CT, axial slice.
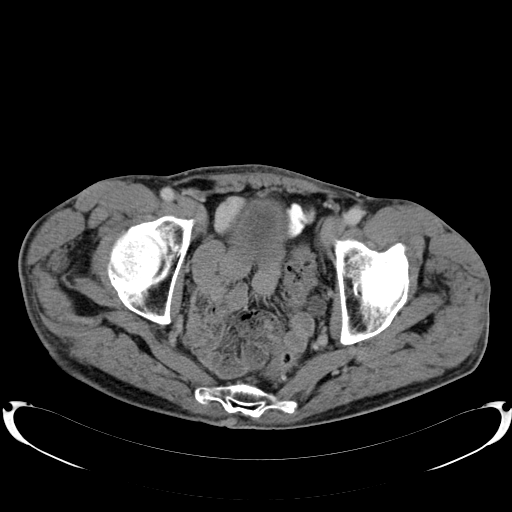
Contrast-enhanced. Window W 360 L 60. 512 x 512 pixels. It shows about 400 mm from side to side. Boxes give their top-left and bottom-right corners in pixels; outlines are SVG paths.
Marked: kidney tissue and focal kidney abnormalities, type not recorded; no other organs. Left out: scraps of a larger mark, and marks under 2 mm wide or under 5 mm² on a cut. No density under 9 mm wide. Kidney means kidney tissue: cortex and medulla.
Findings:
This slice is roughly 12 cm below the level of the kidneys and shows no kidney.